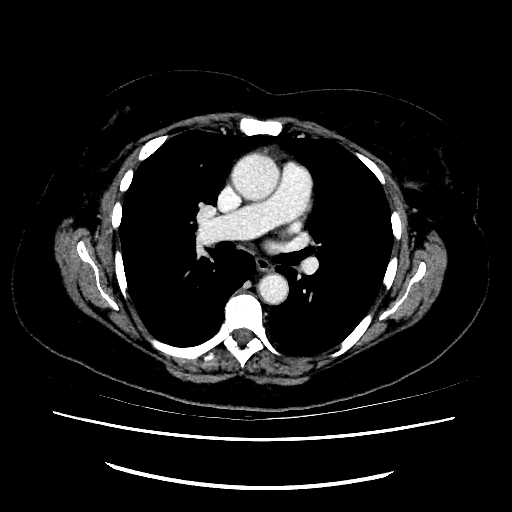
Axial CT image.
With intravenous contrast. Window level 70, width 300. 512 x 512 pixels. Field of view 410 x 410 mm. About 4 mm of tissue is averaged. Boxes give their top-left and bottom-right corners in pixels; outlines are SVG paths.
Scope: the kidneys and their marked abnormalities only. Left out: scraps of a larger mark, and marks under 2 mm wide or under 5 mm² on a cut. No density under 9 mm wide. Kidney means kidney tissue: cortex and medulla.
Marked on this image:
This slice is roughly 13 cm above the level of the kidneys and shows no kidney.